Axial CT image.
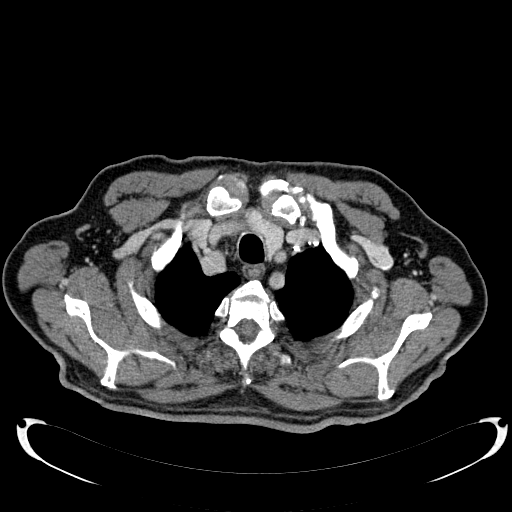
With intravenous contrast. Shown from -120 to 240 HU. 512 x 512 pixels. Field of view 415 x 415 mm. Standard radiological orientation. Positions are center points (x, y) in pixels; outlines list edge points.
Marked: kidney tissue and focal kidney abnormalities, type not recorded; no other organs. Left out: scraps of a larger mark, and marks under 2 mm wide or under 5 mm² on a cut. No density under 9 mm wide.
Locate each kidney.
The slice lies above the level of the kidneys, by about 28 cm; no kidney tissue is cut.
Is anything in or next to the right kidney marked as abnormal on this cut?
No.
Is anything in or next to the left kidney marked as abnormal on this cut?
No.